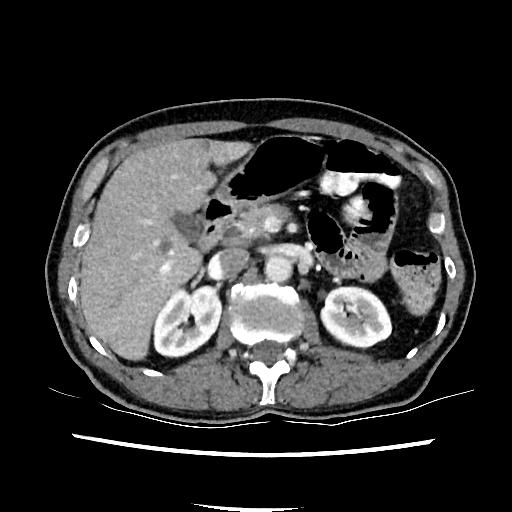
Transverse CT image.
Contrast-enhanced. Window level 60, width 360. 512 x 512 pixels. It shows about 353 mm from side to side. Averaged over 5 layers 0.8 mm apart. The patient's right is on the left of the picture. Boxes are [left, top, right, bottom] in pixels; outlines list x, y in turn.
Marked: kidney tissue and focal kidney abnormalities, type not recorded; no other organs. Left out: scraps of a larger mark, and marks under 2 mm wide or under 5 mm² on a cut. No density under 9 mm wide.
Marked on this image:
Right kidney [152, 284, 224, 359]. The left renal parenchyma is at [319, 285, 394, 350].
No abnormality is recorded in the right kidney on this cut.